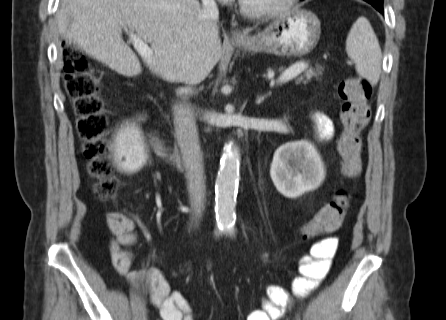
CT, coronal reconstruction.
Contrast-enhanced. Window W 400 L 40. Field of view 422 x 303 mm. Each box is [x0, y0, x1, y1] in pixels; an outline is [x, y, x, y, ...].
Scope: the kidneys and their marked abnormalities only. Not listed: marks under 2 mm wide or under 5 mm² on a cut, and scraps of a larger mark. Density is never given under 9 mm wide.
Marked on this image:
Right kidney [110, 122, 151, 176]. The left renal parenchyma is at [268, 139, 327, 201].
Right renal focal abnormality, at [120, 156, 126, 162]; under 5 mm on this cut.
Focal abnormality of the right kidney, medial lower third, 6 x 6 mm, at [146, 157, 154, 165].